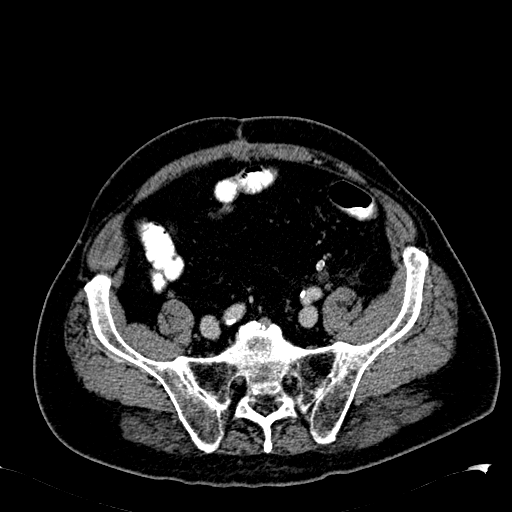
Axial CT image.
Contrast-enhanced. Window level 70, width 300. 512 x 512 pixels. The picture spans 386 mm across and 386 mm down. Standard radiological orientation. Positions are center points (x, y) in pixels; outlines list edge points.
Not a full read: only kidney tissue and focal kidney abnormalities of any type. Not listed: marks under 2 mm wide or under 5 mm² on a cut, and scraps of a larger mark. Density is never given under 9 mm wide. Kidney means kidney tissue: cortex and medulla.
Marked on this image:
No kidney is on this slice, which lies about 5 cm below the level of the kidney.